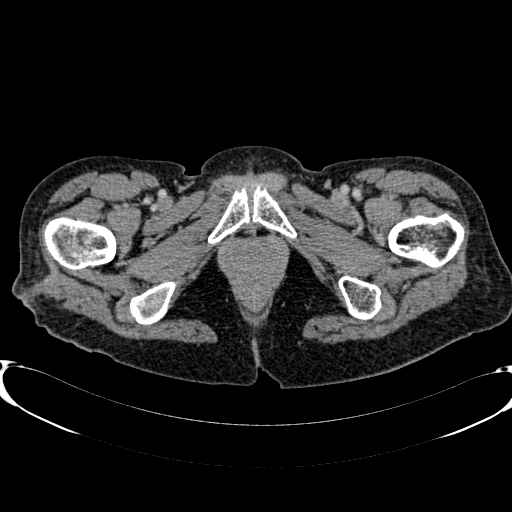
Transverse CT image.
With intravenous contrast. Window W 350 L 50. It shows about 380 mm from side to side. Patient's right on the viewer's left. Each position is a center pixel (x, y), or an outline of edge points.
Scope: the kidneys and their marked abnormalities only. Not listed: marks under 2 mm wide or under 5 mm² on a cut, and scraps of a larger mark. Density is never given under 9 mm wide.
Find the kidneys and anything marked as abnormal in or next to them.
No kidney is on this slice, which lies about 19 cm below the level of the kidneys.